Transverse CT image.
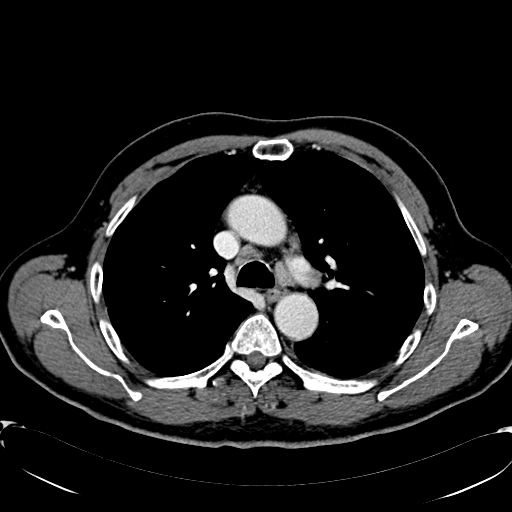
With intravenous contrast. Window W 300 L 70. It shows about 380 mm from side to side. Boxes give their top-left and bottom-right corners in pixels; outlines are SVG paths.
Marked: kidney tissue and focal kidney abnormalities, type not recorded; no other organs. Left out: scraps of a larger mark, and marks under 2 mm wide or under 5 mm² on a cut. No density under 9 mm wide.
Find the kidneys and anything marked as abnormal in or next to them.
The slice lies above the level of the kidney, by roughly 18 cm; no kidney tissue is cut.